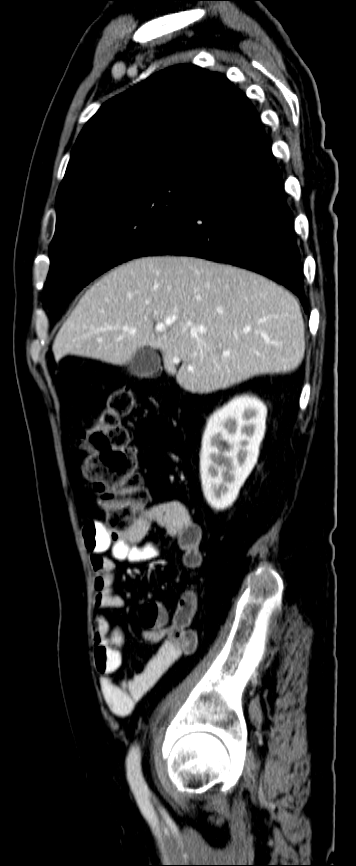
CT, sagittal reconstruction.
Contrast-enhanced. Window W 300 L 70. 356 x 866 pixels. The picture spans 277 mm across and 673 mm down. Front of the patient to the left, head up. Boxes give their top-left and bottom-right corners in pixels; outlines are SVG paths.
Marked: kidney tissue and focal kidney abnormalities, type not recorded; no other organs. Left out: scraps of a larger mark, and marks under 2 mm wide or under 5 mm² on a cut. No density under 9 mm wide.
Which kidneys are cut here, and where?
Right kidney x1=198 y1=393 x2=269 y2=513.
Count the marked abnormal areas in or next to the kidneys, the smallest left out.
None.
No focal abnormality is marked in the right kidney on this image.